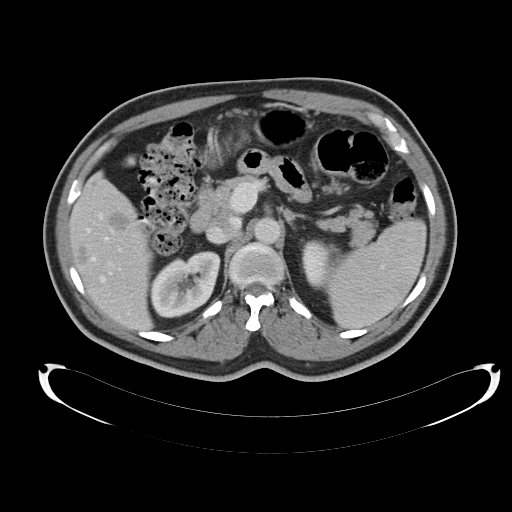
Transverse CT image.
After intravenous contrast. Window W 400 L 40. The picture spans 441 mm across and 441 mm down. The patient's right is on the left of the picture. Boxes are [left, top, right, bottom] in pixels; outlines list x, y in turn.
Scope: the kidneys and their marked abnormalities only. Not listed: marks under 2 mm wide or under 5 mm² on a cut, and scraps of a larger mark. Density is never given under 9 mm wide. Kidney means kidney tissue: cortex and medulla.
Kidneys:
Right kidney tissue: [150, 250, 222, 319]. Left kidney [301, 238, 331, 290], at the level of its upper third.
No focal abnormality is marked in either kidney on this image.